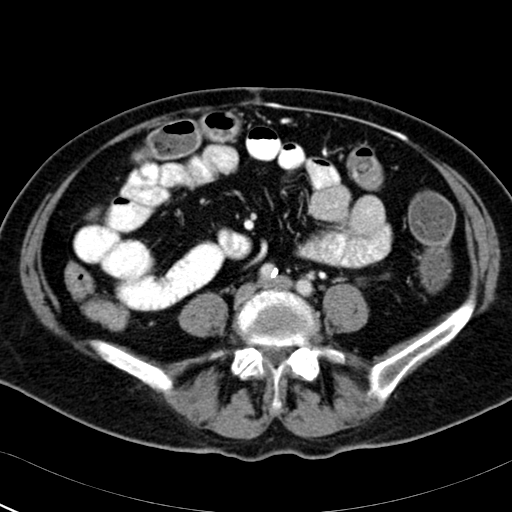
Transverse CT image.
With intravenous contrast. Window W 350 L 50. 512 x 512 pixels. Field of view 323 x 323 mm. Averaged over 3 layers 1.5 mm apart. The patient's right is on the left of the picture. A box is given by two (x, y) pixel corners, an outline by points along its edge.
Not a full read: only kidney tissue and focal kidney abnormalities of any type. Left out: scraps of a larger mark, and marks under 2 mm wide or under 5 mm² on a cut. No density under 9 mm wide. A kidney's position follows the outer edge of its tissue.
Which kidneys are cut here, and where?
No kidney is on this slice, which lies about 3 cm below the level of the kidneys.
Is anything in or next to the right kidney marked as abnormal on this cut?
No.
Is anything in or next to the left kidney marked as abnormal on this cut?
No.